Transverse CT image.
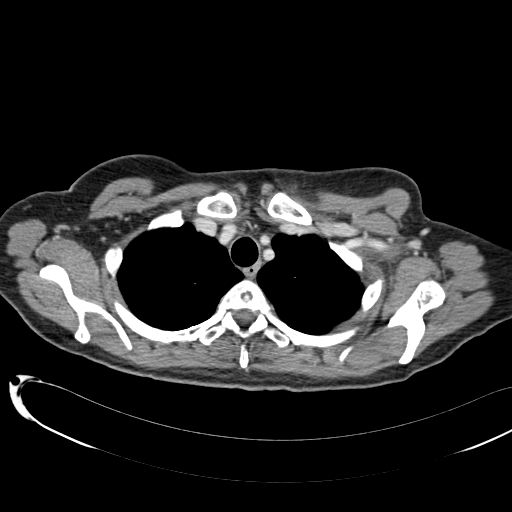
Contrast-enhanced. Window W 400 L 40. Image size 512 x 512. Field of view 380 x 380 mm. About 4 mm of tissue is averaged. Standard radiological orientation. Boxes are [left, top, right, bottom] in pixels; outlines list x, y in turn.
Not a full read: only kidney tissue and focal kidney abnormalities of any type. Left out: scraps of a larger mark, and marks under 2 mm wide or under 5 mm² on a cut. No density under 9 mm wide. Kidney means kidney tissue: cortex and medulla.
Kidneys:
No kidney is on this slice, which lies about 22 cm above the level of the kidneys.